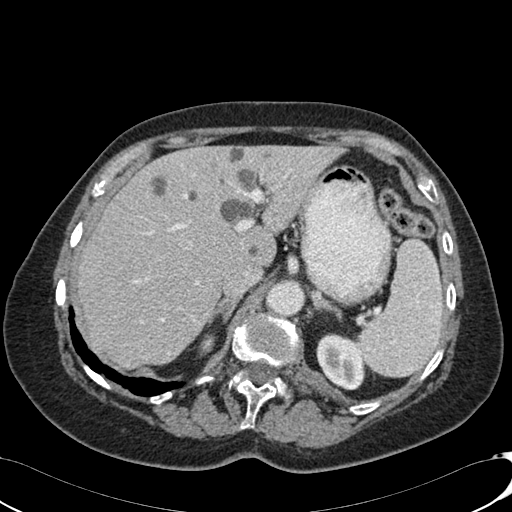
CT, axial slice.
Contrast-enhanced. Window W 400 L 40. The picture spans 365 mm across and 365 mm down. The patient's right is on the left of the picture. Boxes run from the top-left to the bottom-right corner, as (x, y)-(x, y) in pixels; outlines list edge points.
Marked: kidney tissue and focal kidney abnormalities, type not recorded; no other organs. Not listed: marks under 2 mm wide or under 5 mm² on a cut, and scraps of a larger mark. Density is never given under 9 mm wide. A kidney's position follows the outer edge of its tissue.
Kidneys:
The right renal parenchyma is at (196, 335)-(217, 357), cut through its upper pole. The left renal parenchyma is at (315, 333)-(367, 392); the slice crosses its upper pole.
No focal lesion is recorded in either kidney on this cut.